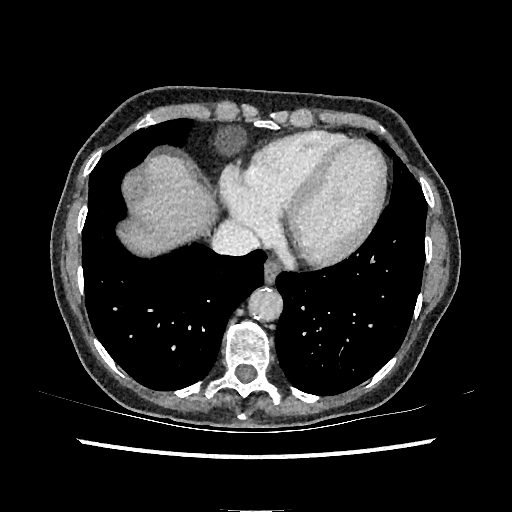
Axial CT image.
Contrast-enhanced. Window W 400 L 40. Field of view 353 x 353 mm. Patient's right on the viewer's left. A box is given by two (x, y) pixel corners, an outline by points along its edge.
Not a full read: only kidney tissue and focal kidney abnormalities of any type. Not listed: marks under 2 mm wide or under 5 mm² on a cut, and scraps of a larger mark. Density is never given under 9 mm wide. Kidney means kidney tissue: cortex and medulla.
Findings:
This slice is roughly 6 cm above the level of the kidneys and shows no kidney.